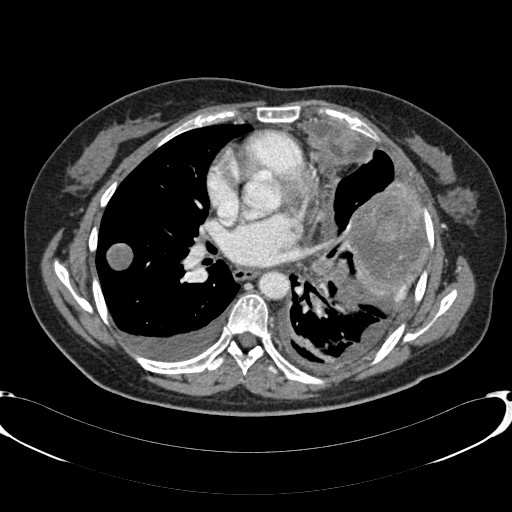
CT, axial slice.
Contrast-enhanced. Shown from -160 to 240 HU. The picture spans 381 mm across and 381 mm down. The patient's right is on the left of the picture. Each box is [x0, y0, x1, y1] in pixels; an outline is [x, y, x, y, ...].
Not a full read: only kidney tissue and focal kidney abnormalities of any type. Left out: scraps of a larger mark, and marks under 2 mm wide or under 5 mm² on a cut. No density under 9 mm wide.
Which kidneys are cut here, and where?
The slice lies above the level of the kidneys, by about 10 cm; no kidney tissue is cut.
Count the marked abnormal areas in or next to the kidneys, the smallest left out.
None.